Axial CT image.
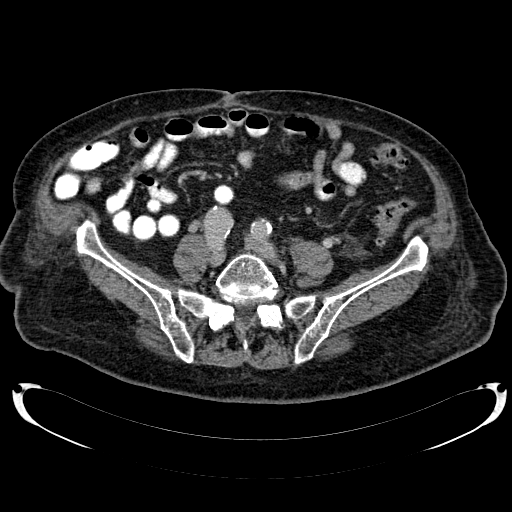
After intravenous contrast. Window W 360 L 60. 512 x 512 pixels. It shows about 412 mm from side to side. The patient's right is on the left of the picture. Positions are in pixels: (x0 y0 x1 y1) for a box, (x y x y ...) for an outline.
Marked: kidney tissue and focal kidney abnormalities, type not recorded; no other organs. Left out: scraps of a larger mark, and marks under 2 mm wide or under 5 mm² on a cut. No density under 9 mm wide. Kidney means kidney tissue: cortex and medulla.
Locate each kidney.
No kidney is on this slice, which lies about 5 cm below the level of the kidneys.
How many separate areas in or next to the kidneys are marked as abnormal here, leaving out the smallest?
None.